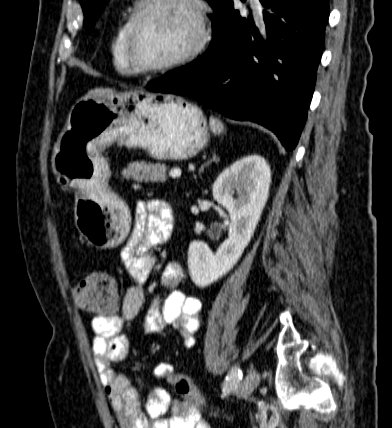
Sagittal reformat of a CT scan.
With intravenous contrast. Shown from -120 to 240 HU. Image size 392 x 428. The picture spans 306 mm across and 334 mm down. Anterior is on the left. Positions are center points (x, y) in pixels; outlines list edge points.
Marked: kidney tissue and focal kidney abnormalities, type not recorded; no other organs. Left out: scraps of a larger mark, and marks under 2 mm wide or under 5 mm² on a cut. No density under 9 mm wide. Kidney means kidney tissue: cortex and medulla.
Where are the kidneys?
Left kidney tissue: outline (252, 154) (258, 154) (264, 158) (270, 169) (268, 198) (263, 208) (263, 211) (260, 214) (259, 221) (254, 231) (254, 234) (251, 237) (249, 244) (240, 256) (237, 263) (231, 269) (217, 280) (214, 280) (211, 284) (207, 286) (199, 286) (192, 280) (188, 271) (188, 252) (192, 242) (203, 242) (210, 248) (213, 253) (216, 253) (229, 235) (229, 225) (231, 222) (231, 218) (227, 210) (218, 202) (215, 201) (213, 197) (212, 186) (224, 169) (230, 167) (239, 159).
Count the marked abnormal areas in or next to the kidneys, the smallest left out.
None.
The left kidney shows no marked abnormality here.